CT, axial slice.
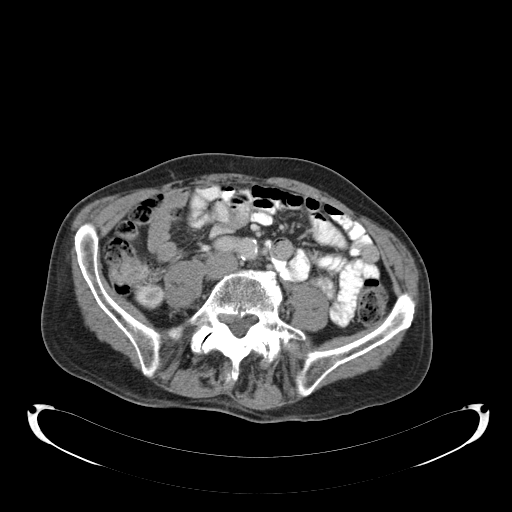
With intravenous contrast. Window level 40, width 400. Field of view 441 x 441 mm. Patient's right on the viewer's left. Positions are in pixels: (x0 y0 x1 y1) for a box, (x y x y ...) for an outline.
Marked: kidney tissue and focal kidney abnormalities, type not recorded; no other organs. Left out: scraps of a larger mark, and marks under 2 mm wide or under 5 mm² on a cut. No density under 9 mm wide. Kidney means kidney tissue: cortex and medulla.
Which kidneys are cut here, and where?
Right kidney (134 284 167 311), at the level of its lower pole. The left kidney is not seen on this cut.
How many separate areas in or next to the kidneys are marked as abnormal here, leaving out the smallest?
None.
The right kidney shows no marked focal lesion here.